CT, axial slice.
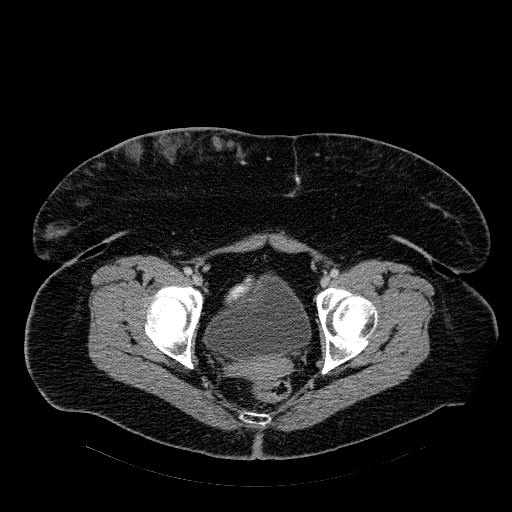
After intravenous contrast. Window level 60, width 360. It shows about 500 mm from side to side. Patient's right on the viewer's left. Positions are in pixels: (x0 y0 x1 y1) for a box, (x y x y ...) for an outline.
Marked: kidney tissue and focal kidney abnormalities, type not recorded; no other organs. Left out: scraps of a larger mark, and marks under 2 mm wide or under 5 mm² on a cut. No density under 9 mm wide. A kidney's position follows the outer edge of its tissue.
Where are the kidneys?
This slice is roughly 19 cm below the level of the kidneys and shows no kidney.
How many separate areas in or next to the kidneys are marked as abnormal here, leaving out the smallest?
None.